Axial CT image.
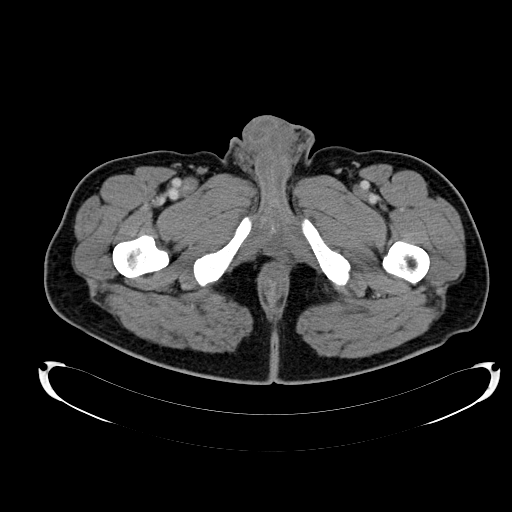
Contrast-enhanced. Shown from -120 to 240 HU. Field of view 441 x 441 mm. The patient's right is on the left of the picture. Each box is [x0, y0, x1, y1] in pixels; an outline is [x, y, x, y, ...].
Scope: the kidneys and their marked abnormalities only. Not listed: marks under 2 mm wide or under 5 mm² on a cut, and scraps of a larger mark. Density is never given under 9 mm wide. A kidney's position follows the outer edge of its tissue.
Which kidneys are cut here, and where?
No kidney is on this slice, which lies roughly 23 cm below the level of the kidneys.
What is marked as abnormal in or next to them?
None.